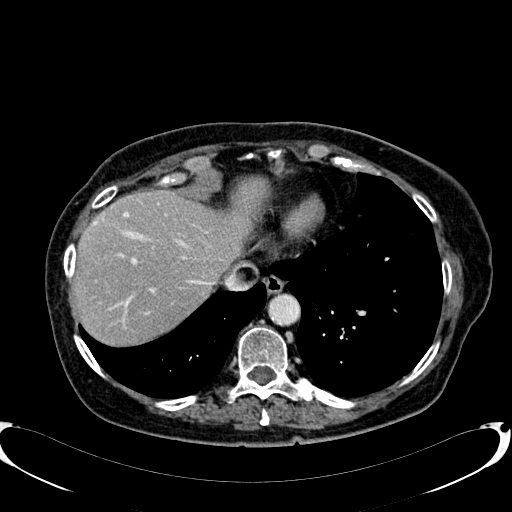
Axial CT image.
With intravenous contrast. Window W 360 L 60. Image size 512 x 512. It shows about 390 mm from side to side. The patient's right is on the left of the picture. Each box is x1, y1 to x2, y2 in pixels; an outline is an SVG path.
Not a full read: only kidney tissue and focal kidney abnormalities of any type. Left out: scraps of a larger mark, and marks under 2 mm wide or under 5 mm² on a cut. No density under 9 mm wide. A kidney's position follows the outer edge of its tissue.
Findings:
No kidney is on this slice, which lies about 6 cm above the level of the kidney.